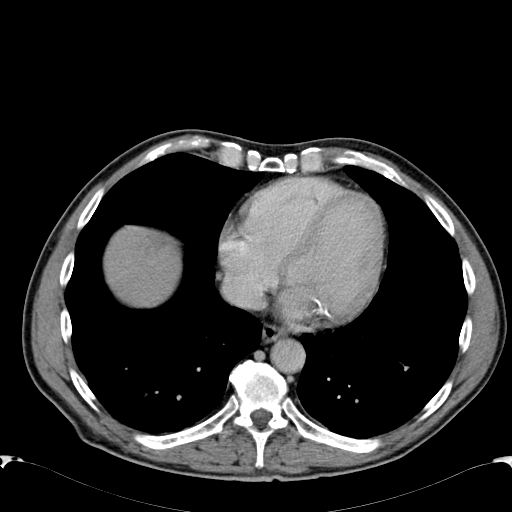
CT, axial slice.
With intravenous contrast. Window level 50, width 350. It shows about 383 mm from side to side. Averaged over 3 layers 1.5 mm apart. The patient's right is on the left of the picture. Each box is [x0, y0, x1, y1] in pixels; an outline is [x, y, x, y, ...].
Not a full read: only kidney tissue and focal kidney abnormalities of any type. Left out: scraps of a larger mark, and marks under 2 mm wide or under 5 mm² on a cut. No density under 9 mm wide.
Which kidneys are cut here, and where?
This slice is roughly 6 cm above the level of the kidneys and shows no kidney.
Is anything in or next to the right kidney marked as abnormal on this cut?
No.
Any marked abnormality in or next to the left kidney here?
No.